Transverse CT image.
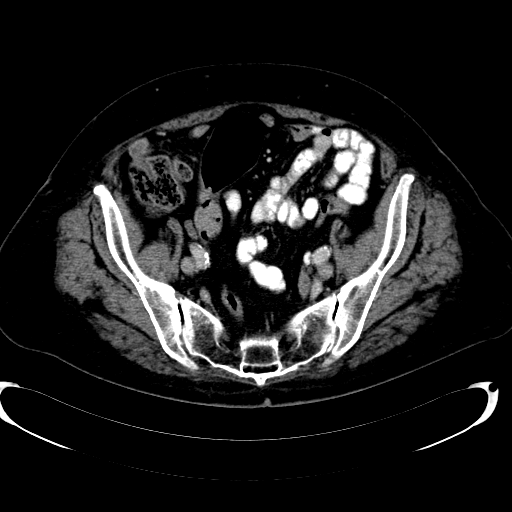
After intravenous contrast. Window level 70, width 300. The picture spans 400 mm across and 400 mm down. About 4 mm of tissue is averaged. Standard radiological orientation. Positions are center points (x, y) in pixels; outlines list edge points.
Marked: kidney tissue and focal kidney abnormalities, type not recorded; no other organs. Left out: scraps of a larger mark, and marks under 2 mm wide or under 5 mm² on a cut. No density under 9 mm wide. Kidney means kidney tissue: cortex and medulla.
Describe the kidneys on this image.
No kidney is on this slice, which lies about 6 cm below the level of the kidneys.